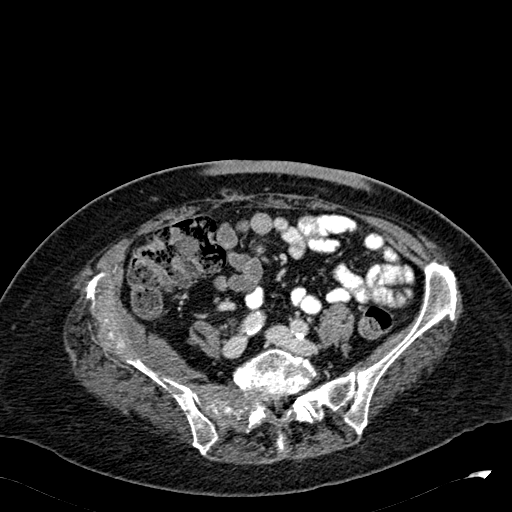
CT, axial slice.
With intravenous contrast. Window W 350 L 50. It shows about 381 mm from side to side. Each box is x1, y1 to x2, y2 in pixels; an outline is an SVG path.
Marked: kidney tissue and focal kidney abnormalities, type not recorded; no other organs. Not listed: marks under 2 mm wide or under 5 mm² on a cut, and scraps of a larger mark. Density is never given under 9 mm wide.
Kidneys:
This slice is about 4 cm below the level of the kidneys and shows no kidney.